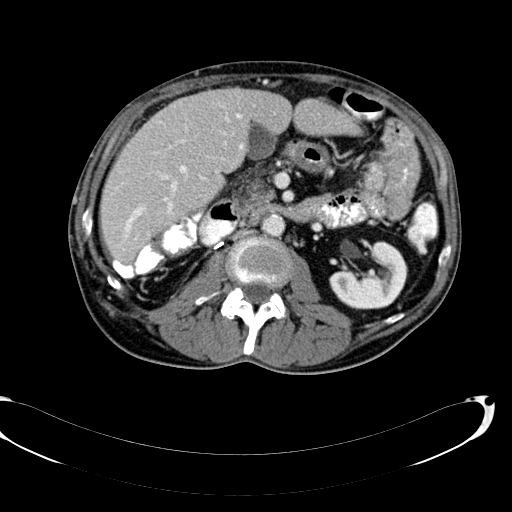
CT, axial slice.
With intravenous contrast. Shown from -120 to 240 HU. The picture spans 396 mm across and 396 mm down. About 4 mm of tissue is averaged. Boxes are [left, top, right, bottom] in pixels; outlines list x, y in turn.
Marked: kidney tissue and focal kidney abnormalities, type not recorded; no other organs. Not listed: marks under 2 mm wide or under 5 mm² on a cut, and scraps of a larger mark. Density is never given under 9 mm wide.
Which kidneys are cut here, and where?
The right renal fossa holds no kidney. Left kidney tissue: outline [376, 242, 388, 243, 396, 248, 398, 251, 400, 251, 403, 259, 405, 260, 407, 268, 405, 286, 403, 287, 397, 299, 392, 304, 384, 306, 383, 308, 353, 308, 352, 306, 345, 304, 336, 296, 336, 294, 332, 290, 330, 278, 332, 275, 339, 272, 353, 273, 358, 281, 361, 281, 362, 279, 370, 277, 382, 278, 387, 270, 375, 260, 374, 254, 371, 251, 372, 244], at the level of its interpolar region.
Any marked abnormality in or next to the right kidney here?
No.
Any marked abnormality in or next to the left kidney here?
No. The left kidney shows no marked lesion here.